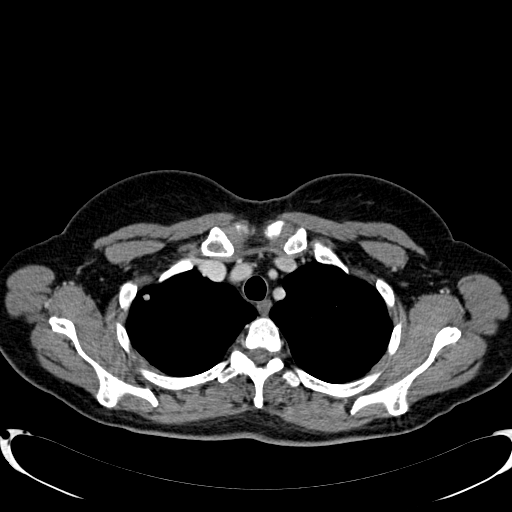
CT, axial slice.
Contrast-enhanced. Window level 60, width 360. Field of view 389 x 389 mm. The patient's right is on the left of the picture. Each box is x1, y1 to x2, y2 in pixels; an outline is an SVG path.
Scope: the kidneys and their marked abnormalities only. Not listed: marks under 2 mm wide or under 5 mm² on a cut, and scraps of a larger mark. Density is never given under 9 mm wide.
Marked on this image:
No kidney is on this slice, which lies about 21 cm above the level of the kidneys.